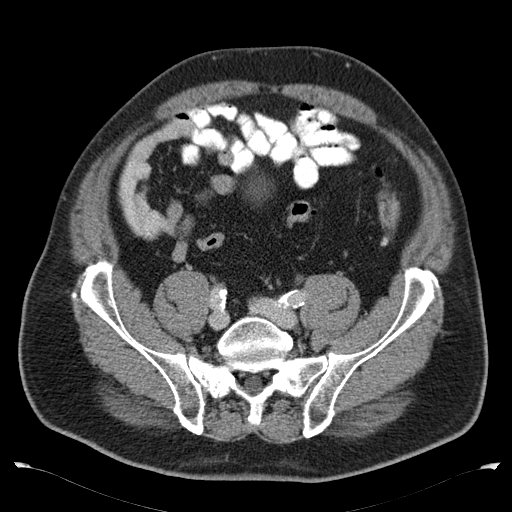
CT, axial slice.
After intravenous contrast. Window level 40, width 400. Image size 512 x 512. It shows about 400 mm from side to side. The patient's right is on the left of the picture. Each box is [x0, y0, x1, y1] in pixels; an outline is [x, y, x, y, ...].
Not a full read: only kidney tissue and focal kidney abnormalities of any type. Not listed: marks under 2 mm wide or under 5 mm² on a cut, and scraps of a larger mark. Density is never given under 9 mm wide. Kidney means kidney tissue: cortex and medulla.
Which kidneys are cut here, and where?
The slice lies below the level of the kidneys, by roughly 7 cm; no kidney tissue is cut.
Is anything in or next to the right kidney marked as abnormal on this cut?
No.
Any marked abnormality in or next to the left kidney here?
No.